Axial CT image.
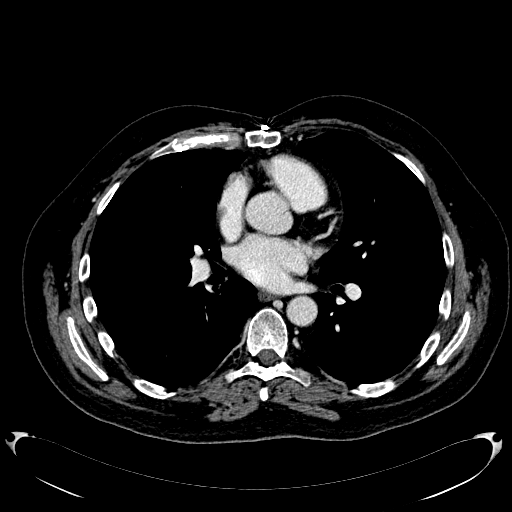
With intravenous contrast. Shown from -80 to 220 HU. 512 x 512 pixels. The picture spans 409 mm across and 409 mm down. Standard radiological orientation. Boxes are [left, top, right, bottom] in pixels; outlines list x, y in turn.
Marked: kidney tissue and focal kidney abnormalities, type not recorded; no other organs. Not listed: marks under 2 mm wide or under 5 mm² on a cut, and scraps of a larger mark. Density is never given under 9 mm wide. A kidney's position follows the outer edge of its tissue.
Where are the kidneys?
This slice is about 11 cm above the level of the kidneys and shows no kidney.
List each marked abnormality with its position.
None.